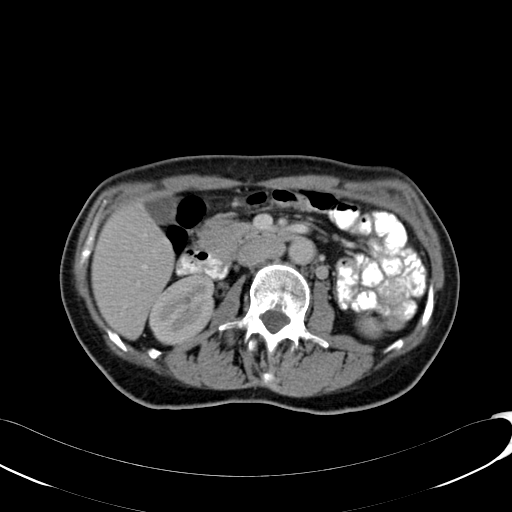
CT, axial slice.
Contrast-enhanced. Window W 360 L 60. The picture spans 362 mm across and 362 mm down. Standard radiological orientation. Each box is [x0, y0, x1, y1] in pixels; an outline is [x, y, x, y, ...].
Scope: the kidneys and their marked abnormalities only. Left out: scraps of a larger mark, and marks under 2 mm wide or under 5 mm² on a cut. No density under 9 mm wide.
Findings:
Right kidney [148, 272, 216, 347]. Left kidney tissue: [354, 313, 385, 340], cut through its lower pole.
No lesion is recorded in either kidney on this cut.